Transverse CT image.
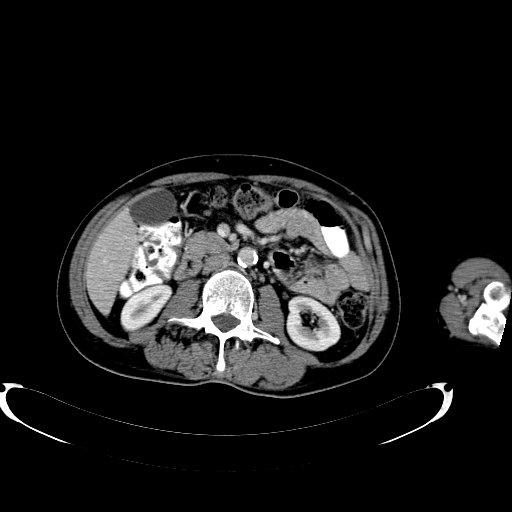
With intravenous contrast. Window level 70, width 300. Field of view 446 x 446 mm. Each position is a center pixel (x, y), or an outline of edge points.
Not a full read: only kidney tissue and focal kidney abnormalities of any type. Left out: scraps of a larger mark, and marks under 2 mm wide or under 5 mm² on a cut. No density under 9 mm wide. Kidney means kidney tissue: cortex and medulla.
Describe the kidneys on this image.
Right kidney tissue: outline (153, 285) (169, 286) (172, 289) (171, 298) (159, 311) (158, 314) (142, 328) (133, 331) (125, 330) (121, 324) (121, 314) (125, 305) (132, 296) (146, 287) (153, 287); the slice crosses its lower pole. Left kidney tissue: outline (301, 296) (313, 298) (326, 306) (336, 319) (339, 326) (341, 327) (341, 336) (338, 341) (329, 348) (322, 351) (312, 351) (304, 349) (292, 341) (287, 329) (287, 317) (290, 312) (289, 301) (291, 299).
No focal lesion is recorded in either kidney on this cut.